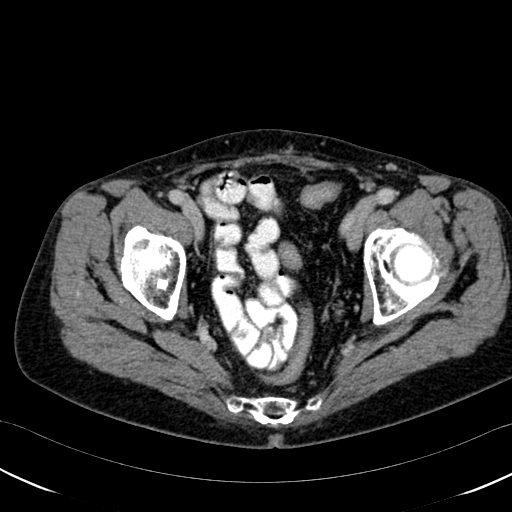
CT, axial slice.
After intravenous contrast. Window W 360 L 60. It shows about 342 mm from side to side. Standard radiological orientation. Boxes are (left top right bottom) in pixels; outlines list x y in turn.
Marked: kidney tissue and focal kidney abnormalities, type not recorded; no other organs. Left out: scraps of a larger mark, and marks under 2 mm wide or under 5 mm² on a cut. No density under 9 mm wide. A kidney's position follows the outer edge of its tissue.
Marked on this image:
This slice is about 11 cm below the level of the kidneys and shows no kidney.